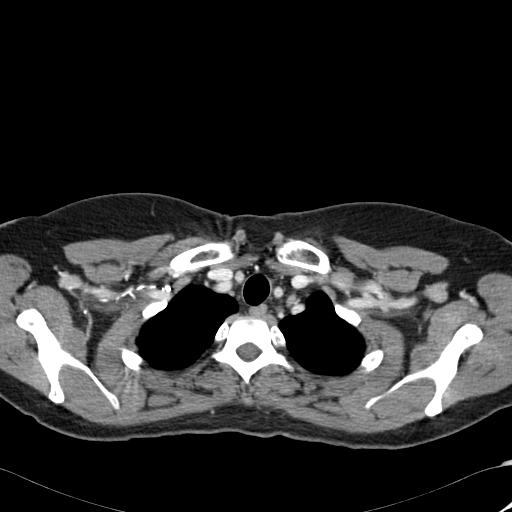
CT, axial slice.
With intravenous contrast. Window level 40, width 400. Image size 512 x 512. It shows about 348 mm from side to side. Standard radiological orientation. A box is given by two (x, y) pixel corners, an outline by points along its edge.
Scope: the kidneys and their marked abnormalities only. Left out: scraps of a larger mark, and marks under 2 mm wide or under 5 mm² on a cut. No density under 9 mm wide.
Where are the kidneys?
The slice lies above the level of the kidneys, by roughly 24 cm; no kidney tissue is cut.
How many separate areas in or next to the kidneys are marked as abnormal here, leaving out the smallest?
None.